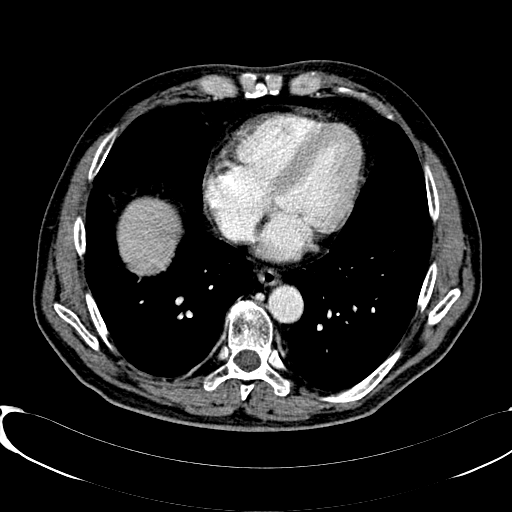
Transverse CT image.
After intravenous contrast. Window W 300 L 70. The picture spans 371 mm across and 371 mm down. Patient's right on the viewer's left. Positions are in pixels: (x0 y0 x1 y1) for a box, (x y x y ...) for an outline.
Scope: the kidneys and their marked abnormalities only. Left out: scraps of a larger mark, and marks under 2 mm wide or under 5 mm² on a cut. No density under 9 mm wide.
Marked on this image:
The slice lies above the level of the kidneys, by roughly 9 cm; no kidney tissue is cut.